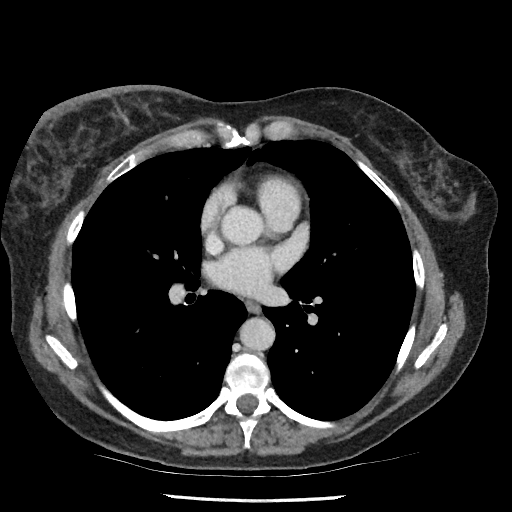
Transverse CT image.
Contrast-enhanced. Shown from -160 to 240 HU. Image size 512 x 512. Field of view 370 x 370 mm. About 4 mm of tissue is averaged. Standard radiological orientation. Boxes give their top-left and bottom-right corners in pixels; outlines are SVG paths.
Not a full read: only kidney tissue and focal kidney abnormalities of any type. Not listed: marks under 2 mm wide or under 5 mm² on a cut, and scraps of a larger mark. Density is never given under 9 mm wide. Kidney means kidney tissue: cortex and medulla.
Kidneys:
The slice lies above the level of the kidneys, by roughly 13 cm; no kidney tissue is cut.